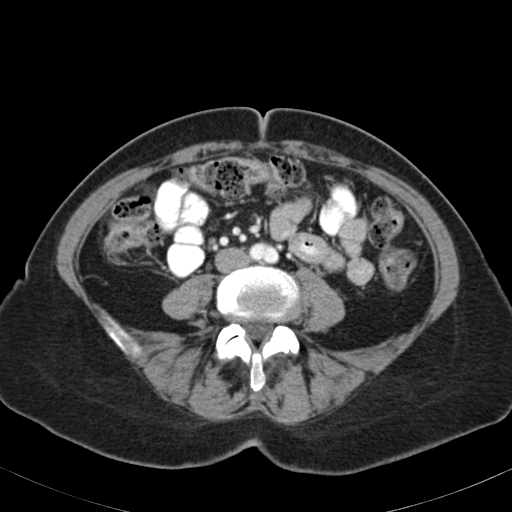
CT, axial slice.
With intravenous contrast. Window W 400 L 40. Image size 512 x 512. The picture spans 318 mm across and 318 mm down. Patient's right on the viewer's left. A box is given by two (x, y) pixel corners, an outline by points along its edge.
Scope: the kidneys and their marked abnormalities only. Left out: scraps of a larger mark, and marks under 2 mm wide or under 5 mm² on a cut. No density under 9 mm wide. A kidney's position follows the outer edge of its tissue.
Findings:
The slice lies below the level of the kidneys, by about 4 cm; no kidney tissue is cut.